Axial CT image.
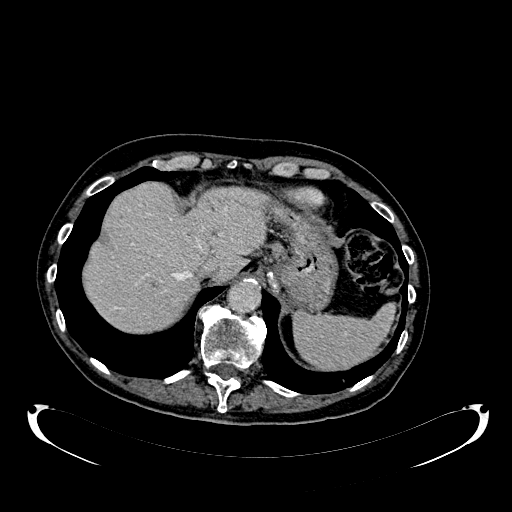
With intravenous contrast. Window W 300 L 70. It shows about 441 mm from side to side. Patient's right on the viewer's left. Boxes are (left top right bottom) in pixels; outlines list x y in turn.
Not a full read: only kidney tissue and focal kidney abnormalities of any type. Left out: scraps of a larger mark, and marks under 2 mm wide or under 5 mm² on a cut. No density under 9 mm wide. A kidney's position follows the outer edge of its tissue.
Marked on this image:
This slice is less than 3 cm above the level of the kidneys and shows no kidney.